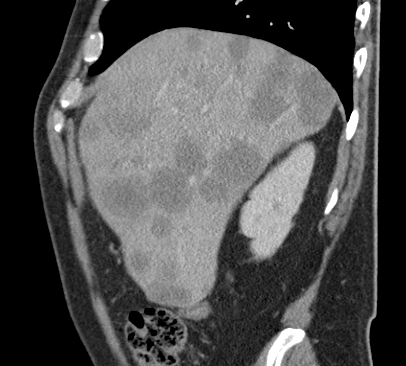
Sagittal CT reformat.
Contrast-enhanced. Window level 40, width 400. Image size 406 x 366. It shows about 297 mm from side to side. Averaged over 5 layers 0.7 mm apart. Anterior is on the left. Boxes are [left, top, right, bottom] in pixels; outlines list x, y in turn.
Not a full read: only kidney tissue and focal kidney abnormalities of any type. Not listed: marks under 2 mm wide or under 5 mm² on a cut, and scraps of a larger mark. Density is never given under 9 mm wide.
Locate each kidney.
Right kidney tissue: [238, 141, 317, 259].
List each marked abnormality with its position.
No focal abnormality is marked in the right kidney on this image.